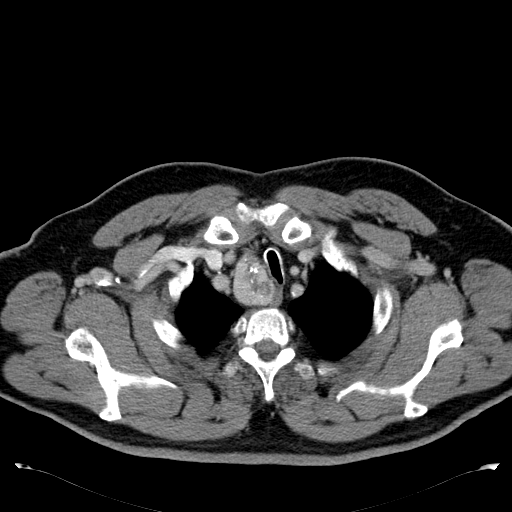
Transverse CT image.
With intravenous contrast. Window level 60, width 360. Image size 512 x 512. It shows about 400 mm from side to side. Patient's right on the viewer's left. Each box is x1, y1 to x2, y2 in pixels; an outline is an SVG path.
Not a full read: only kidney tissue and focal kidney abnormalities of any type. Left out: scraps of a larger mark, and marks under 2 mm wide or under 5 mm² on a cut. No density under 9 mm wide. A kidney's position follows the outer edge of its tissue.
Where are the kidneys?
The slice lies above the level of the kidneys, by about 25 cm; no kidney tissue is cut.
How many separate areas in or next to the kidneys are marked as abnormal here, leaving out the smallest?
None.